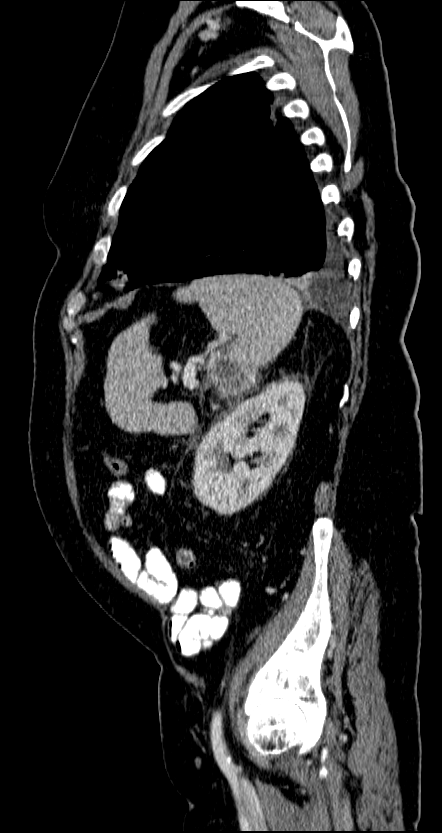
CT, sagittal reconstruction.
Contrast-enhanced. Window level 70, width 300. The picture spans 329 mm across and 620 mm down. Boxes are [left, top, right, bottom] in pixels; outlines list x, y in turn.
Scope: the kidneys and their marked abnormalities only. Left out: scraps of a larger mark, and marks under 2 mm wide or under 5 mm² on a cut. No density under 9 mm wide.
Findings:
Left kidney tissue: [191, 379, 308, 518].
| Finding | Site and notes | Size | Density | Location |
|---|---|---|---|---|
| mass next to the left kidney | more likely arising from the adrenal gland than from the kidney | 2.4 x 1.8 cm | average density 40 HU | [213, 354, 243, 386] |